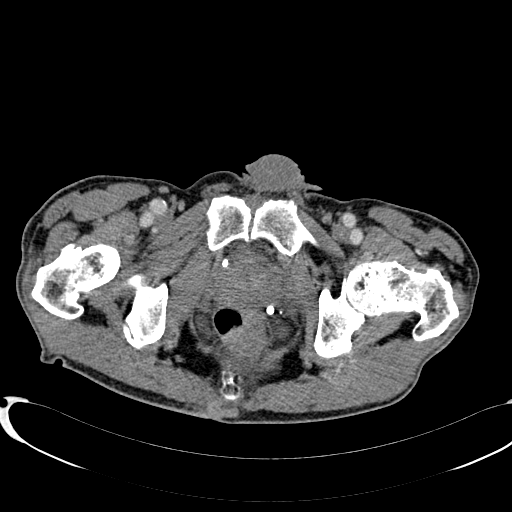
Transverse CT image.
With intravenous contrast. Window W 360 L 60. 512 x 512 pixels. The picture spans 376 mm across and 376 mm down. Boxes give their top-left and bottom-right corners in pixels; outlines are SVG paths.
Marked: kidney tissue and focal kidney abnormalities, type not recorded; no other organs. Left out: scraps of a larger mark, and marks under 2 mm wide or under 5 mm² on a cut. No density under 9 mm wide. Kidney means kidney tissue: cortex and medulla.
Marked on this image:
The slice lies below the level of the kidneys, by about 21 cm; no kidney tissue is cut.